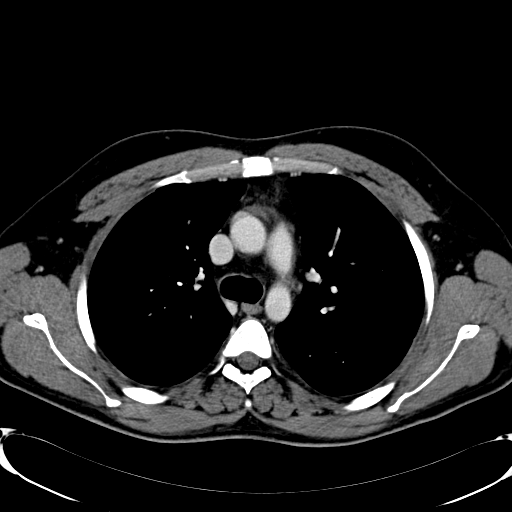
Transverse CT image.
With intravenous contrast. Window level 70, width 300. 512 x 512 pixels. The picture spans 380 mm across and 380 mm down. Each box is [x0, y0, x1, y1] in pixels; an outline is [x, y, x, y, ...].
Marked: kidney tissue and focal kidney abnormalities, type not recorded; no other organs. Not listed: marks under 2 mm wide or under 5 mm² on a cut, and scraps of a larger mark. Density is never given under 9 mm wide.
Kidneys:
This slice is roughly 16 cm above the level of the kidneys and shows no kidney.